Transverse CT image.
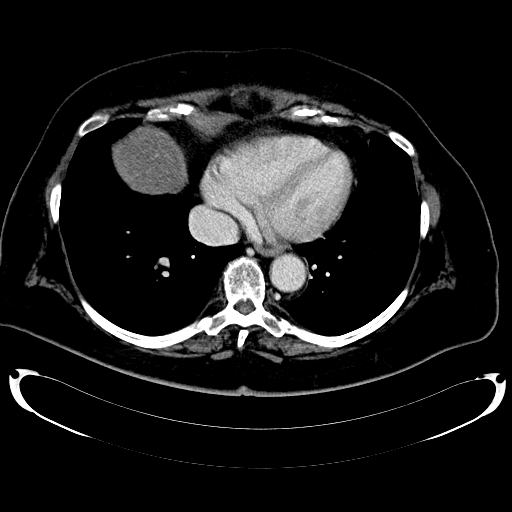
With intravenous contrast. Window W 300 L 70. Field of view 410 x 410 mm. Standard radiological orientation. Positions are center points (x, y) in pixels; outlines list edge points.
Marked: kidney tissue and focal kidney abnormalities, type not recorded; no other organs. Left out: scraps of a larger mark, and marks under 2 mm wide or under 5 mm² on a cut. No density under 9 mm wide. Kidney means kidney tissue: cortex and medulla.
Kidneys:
No kidney is on this slice, which lies roughly 12 cm above the level of the kidney.